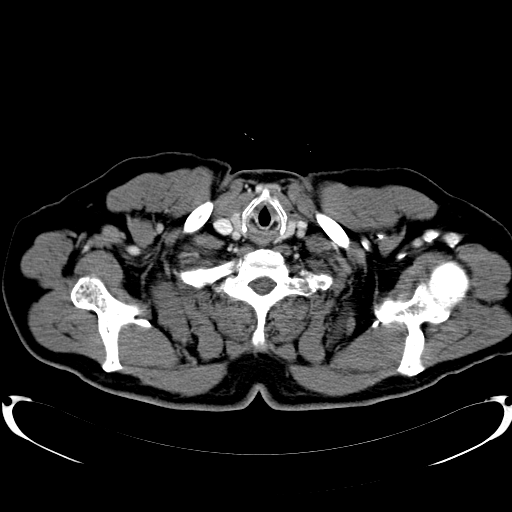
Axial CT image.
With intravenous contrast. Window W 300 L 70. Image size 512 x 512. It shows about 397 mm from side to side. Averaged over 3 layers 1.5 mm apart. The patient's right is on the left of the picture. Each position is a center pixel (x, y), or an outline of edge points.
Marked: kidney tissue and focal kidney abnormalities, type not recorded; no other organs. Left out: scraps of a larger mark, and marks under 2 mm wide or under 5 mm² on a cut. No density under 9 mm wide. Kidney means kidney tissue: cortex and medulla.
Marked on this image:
No kidney is on this slice, which lies about 28 cm above the level of the kidneys.